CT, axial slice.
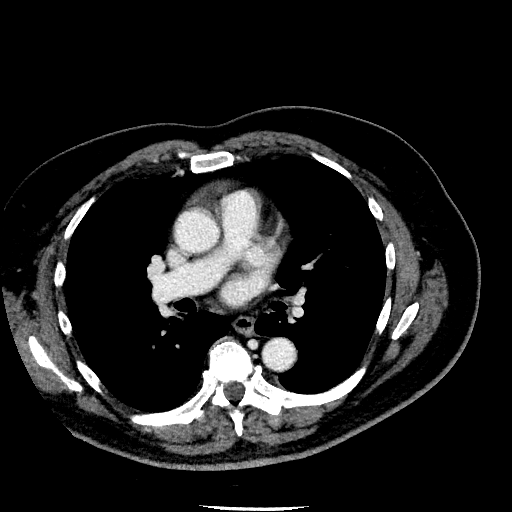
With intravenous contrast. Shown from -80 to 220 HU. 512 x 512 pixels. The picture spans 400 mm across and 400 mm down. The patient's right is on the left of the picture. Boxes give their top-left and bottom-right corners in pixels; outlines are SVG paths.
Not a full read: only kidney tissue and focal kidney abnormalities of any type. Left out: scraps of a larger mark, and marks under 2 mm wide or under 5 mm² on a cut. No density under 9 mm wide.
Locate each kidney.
This slice is about 12 cm above the level of the kidney and shows no kidney.
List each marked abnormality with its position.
None.